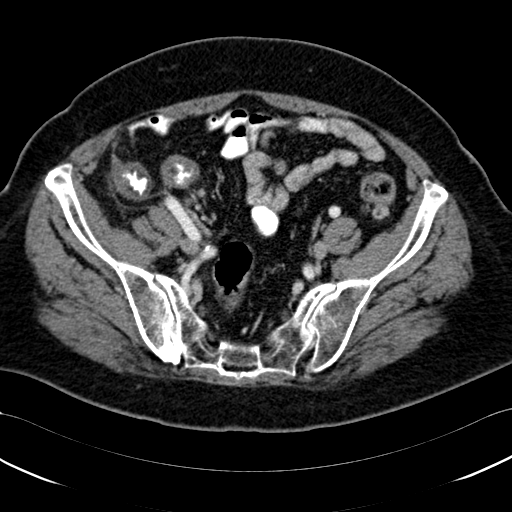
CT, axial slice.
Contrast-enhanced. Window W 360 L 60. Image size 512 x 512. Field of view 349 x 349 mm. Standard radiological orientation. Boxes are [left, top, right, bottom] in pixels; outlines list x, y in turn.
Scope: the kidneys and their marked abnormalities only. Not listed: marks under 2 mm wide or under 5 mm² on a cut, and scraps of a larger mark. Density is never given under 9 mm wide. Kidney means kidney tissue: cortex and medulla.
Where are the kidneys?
No kidney is on this slice, which lies roughly 8 cm below the level of the kidneys.
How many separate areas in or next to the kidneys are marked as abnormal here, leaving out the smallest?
None.